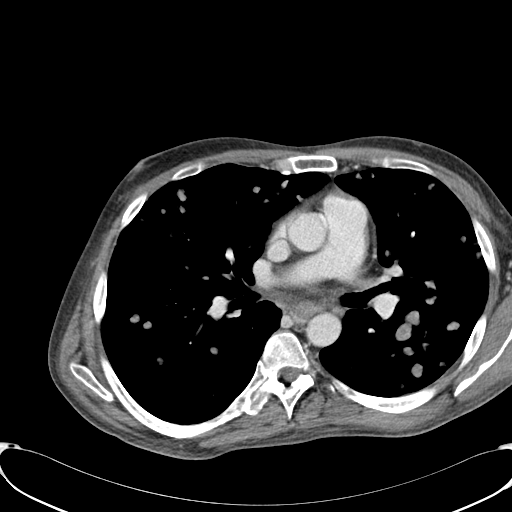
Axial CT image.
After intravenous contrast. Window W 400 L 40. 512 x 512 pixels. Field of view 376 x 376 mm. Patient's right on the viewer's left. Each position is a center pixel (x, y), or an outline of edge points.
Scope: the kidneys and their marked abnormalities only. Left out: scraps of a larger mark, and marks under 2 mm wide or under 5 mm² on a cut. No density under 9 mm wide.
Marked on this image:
This slice is roughly 15 cm above the level of the kidneys and shows no kidney.